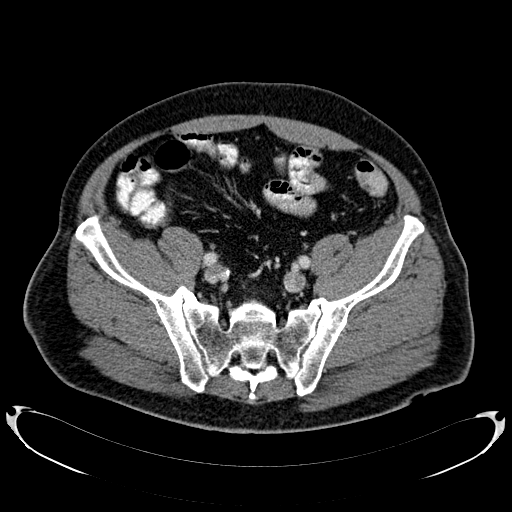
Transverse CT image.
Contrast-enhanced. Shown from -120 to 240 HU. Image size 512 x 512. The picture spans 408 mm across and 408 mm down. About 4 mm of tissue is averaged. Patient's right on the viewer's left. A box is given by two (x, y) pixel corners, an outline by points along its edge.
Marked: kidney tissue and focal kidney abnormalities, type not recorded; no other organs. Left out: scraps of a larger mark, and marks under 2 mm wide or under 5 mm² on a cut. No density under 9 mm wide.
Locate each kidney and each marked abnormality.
This slice is roughly 6 cm below the level of the kidneys and shows no kidney.